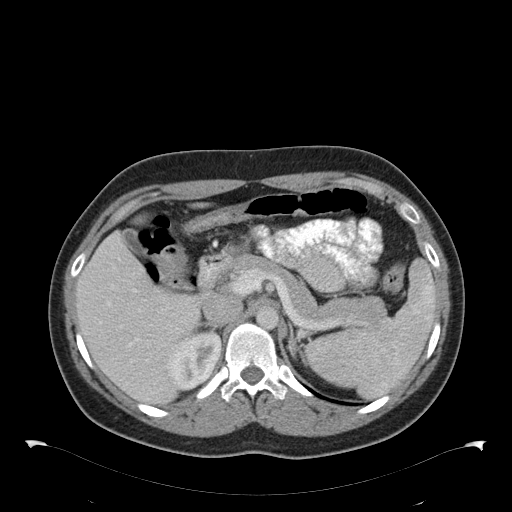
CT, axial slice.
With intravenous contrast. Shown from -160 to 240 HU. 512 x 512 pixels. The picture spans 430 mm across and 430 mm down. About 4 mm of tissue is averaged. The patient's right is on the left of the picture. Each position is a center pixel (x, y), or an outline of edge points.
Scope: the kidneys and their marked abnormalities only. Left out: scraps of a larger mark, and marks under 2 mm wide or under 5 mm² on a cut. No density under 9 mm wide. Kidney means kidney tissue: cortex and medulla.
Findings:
Right kidney tissue: outline (200, 334) (217, 334) (221, 339) (221, 353) (210, 376) (193, 389) (189, 391) (183, 391) (177, 387) (171, 378) (169, 372) (169, 361) (173, 352) (180, 345) (185, 341) (192, 339), at the level of its upper pole. The left kidney ends at about this level.
No focal abnormality is marked in the right kidney on this image.